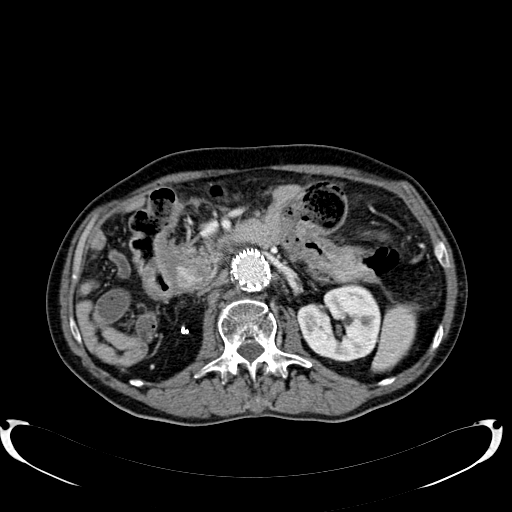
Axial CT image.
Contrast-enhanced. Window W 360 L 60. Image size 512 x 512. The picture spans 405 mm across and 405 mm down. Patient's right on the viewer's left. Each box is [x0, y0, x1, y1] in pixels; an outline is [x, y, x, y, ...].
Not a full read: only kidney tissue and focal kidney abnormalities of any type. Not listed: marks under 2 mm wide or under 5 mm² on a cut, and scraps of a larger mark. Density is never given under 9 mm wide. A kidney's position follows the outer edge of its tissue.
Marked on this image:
The right kidney is absent. The left renal parenchyma is at [296, 284, 383, 364].
[{"finding": "lesion", "kidney": "left", "site": "lateral part", "size": "10 x 8 mm", "location": "[359, 315, 373, 326]"}]